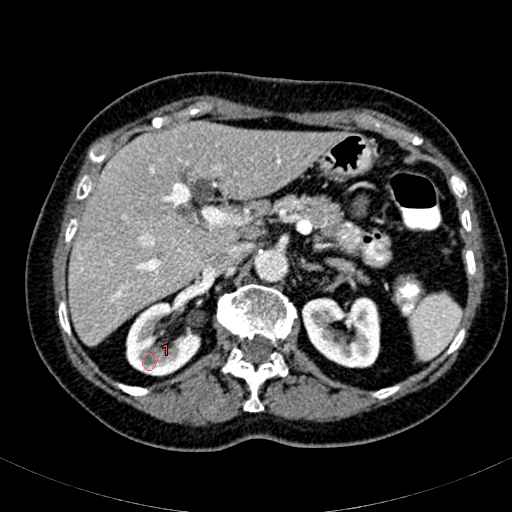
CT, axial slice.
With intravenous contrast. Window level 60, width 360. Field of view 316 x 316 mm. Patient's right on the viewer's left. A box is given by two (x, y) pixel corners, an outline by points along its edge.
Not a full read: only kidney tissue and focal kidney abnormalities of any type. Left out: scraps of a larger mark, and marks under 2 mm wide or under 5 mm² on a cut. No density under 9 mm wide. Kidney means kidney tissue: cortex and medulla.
Right kidney (124, 301)-(201, 378); the slice crosses its middle third. Left kidney tissue: (301, 296)-(381, 369).
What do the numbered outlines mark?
1. The right kidney has an abnormality of 9 x 7 mm, posterior part.